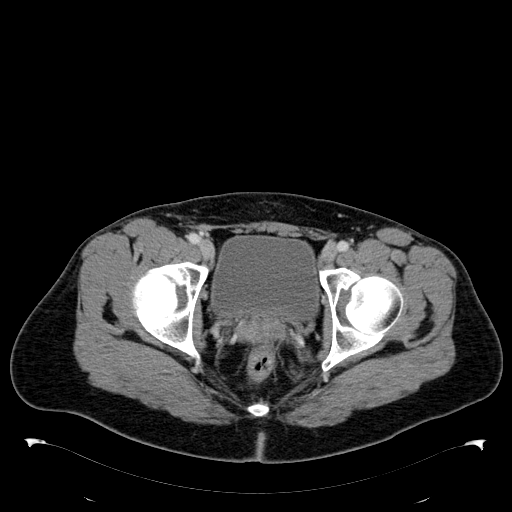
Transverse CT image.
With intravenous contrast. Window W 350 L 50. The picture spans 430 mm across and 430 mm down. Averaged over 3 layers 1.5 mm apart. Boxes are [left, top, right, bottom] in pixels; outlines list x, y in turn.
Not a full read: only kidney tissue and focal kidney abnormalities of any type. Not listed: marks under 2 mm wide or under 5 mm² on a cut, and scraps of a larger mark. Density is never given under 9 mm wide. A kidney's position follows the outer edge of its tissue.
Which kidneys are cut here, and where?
The slice lies below the level of the kidneys, by roughly 20 cm; no kidney tissue is cut.
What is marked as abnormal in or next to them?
None.